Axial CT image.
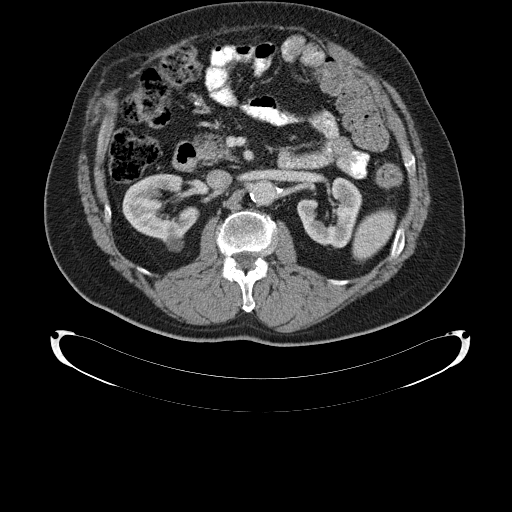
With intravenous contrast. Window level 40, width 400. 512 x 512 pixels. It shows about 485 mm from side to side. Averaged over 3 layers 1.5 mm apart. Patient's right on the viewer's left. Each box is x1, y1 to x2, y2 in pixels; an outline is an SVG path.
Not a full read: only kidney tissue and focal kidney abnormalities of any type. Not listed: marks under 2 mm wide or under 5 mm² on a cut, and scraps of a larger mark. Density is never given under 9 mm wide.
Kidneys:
Right kidney tissue: outline M155 175H176L181 178V184L179 188L162 189L153 199L156 207L151 211L158 218L163 220L174 219L180 213L189 208H195L198 211L195 223L181 238L176 234H171L164 241L156 237H152L150 235L140 232L133 227L128 221L123 211V202L128 190L141 180Z; the slice crosses its middle third. Left kidney tissue: outline M337 178H344L352 183L356 186L361 194V205L356 218L352 236L350 237L347 244L340 248L328 244L323 245L312 240L305 231L297 210L298 204L302 200H315L318 203L316 210V219L322 222L326 227L334 226L338 220L337 209L340 204L333 194V183Z.
- Lesion of the right kidney, posteromedial part, 2.0 x 1.8 cm, at x1=164 y1=233 x2=186 y2=254; attenuation near 15 HU, hypodense to the adjacent parenchyma (115 HU).
No focal abnormality is marked in the left kidney on this image.